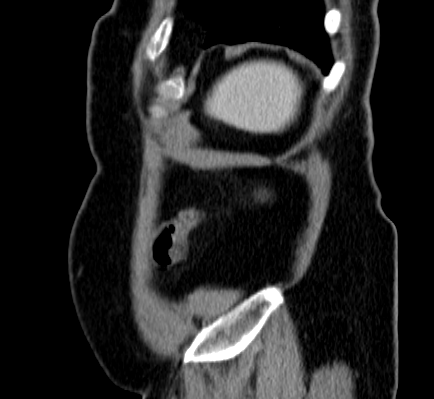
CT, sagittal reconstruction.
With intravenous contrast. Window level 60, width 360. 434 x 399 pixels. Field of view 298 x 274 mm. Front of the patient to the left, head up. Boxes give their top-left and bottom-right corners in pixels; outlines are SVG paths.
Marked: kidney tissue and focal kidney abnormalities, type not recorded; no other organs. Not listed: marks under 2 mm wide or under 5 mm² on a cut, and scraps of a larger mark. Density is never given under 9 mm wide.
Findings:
On the left, this cut meets only the lesion; it joins the kidney tissue on other slices.
Left renal lesion, at x1=254 y1=188 x2=271 y2=198; only its edge is cut here.